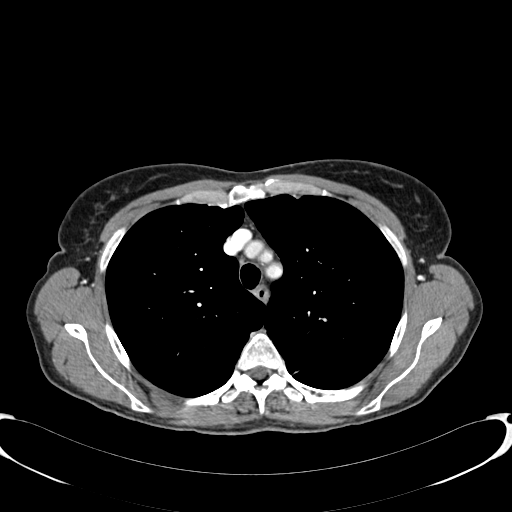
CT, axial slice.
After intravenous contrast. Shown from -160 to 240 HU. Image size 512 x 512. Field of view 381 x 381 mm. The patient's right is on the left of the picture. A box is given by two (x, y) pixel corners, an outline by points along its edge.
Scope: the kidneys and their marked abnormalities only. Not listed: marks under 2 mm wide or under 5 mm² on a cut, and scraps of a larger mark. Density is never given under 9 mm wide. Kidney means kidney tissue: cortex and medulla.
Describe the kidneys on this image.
The slice lies above the level of the kidneys, by roughly 21 cm; no kidney tissue is cut.